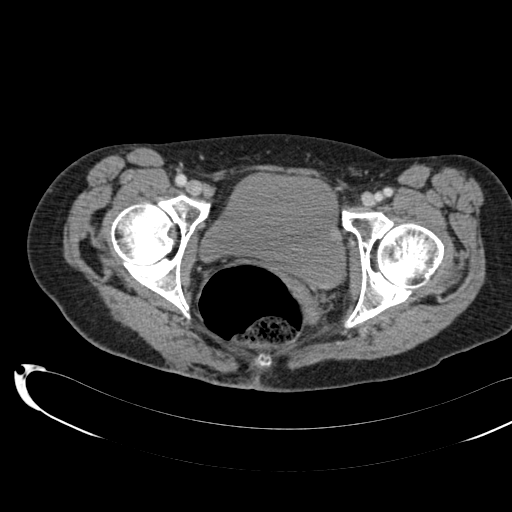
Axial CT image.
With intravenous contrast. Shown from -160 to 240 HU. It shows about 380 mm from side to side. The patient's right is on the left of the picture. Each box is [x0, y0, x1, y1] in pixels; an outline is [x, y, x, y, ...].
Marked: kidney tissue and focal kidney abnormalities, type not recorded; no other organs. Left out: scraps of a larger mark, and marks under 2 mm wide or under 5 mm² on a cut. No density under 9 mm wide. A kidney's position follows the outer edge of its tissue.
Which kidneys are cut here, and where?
No kidney is on this slice, which lies roughly 20 cm below the level of the kidneys.
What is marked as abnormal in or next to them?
None.